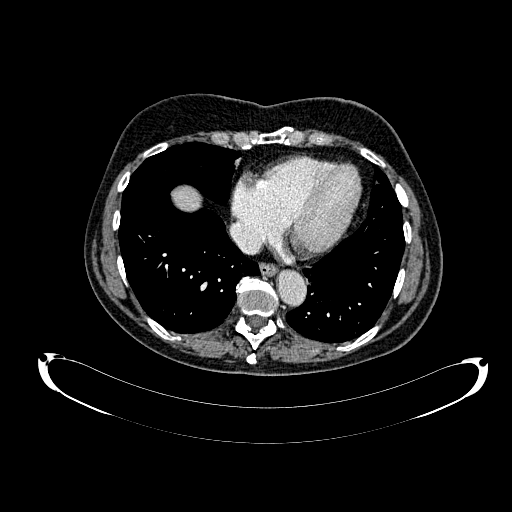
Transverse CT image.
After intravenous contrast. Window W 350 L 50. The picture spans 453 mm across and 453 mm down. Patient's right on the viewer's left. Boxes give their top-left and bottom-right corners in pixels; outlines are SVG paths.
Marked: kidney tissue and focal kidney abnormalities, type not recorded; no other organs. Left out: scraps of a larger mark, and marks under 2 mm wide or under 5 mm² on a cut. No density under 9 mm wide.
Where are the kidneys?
The slice lies above the level of the kidneys, by roughly 8 cm; no kidney tissue is cut.
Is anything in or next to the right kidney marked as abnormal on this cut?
No.
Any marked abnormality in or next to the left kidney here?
No.